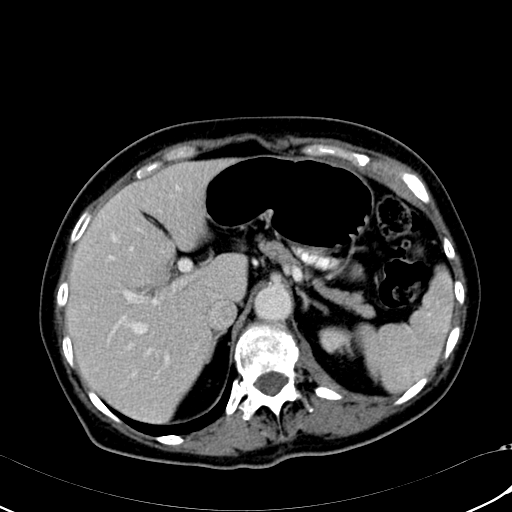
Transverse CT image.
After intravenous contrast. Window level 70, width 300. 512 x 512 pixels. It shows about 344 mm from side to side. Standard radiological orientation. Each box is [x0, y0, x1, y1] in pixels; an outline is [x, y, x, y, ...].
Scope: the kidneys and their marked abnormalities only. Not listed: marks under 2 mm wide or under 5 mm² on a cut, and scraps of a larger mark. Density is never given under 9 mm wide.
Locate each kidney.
No right kidney on this image. Left kidney [318, 327, 354, 354], cut through its upper third.
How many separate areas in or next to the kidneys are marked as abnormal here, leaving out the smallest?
One.
- Focal abnormality of the left kidney, at [349, 336, 362, 357]; seen only at its margin on this cut.